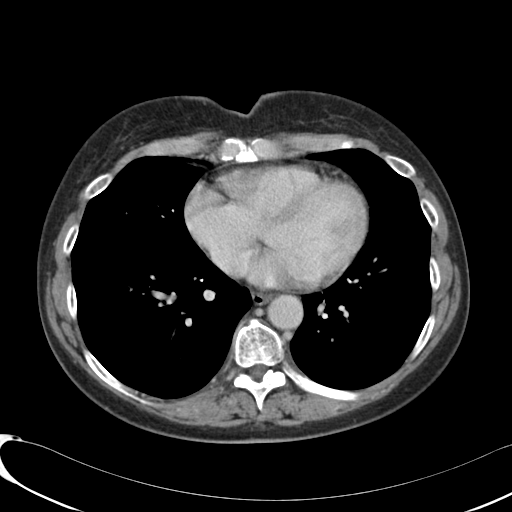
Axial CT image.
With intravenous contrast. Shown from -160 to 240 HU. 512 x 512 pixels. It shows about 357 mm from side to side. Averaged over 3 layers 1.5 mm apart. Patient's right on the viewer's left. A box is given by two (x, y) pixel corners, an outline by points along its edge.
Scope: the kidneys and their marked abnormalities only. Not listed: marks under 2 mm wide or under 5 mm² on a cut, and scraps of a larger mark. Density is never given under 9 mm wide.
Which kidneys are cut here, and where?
The slice lies above the level of the kidneys, by about 9 cm; no kidney tissue is cut.
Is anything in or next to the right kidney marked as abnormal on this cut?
No.
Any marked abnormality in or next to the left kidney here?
No.